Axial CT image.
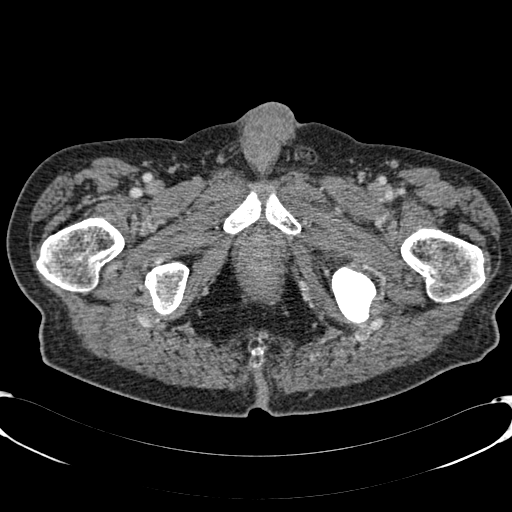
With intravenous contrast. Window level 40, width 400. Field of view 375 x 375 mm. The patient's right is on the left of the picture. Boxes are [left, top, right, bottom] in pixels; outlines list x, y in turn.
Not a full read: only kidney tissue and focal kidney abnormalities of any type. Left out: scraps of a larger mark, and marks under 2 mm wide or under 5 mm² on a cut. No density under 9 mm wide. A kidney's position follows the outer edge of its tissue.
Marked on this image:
The slice lies below the level of the kidneys, by about 21 cm; no kidney tissue is cut.